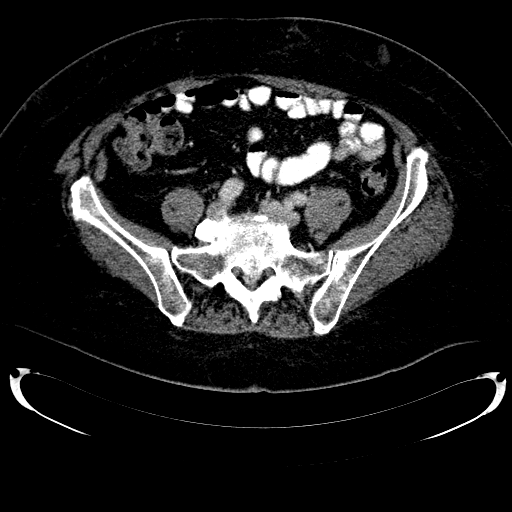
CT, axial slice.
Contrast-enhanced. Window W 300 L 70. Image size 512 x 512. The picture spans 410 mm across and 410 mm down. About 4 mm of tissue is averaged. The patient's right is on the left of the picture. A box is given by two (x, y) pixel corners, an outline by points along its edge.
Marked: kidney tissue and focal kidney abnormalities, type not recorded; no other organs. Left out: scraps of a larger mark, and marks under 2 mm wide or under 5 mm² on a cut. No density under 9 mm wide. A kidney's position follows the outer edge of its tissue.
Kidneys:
The slice lies below the level of the kidney, by about 4 cm; no kidney tissue is cut.